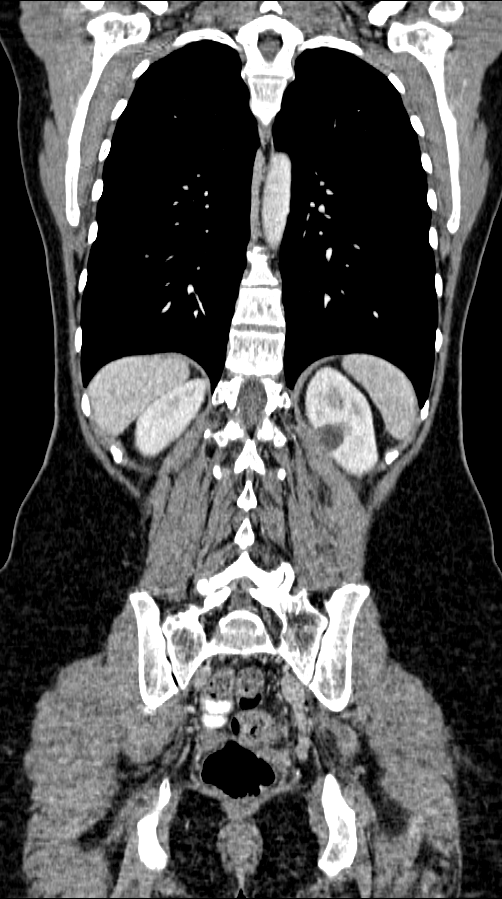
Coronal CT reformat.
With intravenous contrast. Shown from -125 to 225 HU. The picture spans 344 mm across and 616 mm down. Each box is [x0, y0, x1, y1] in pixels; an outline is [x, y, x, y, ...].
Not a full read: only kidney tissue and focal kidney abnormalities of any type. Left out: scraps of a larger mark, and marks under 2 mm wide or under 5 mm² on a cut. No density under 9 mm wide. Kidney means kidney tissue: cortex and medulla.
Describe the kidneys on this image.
Right kidney tissue: [133, 379, 209, 461]. Left kidney tissue: outline [322, 368, 333, 368, 341, 372, 349, 381, 360, 390, 368, 400, 370, 405, 374, 424, 374, 437, 379, 451, 379, 463, 377, 465, 377, 468, 373, 472, 369, 473, 366, 477, 363, 477, 361, 479, 352, 477, 347, 473, 332, 455, 332, 451, 335, 451, 344, 442, 344, 434, 342, 428, 335, 427, 331, 424, 324, 424, 315, 429, 307, 416, 305, 401, 308, 385, 316, 372].
[{"finding": "lesion", "kidney": "left", "site": "medial part", "size": "20 x 19 mm", "density": "average density 5 HU, darker than the nearby kidney tissue (about 165 HU)", "location": "outline [323, 424, 332, 424, 336, 427, 342, 427, 343, 429, 344, 443, 336, 451, 332, 451, 330, 453, 326, 451, 324, 444, 317, 436, 318, 435, 318, 427]"}]
No focal abnormality is marked in the right kidney on this image.